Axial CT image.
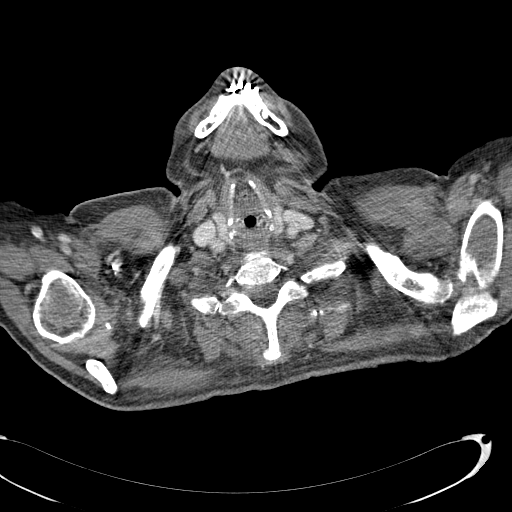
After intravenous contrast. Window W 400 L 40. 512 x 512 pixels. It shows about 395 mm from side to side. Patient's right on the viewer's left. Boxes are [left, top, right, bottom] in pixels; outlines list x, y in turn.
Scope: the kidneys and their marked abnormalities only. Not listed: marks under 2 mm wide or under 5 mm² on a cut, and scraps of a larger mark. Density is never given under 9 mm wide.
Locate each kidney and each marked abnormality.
The slice lies above the level of the kidneys, by roughly 26 cm; no kidney tissue is cut.